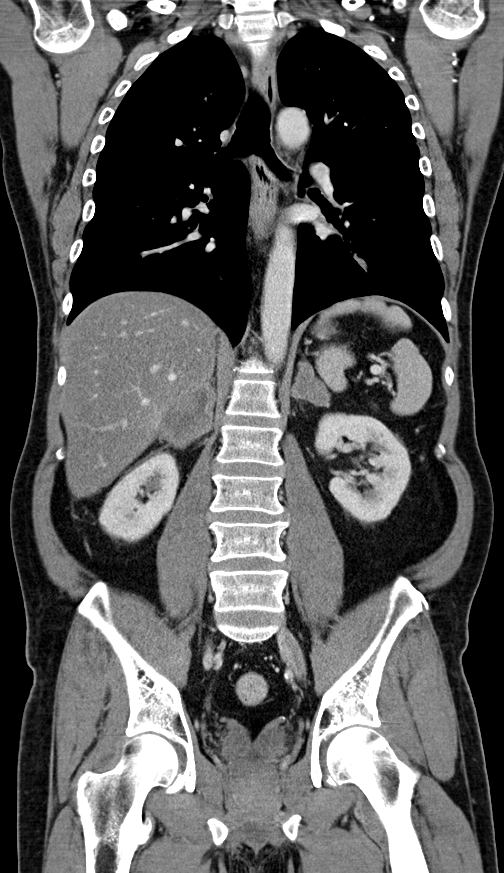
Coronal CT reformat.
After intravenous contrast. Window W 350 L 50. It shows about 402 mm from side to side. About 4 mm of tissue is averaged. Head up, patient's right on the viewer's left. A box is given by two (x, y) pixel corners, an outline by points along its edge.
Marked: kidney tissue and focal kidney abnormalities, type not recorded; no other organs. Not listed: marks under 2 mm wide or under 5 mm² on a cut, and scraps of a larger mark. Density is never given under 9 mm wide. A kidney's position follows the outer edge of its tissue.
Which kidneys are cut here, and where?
Right kidney tissue: (98, 451)-(180, 543). Left kidney tissue: (315, 412)-(412, 524).
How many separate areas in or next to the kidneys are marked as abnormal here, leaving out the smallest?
None.
No focal lesion is recorded in either kidney on this cut.